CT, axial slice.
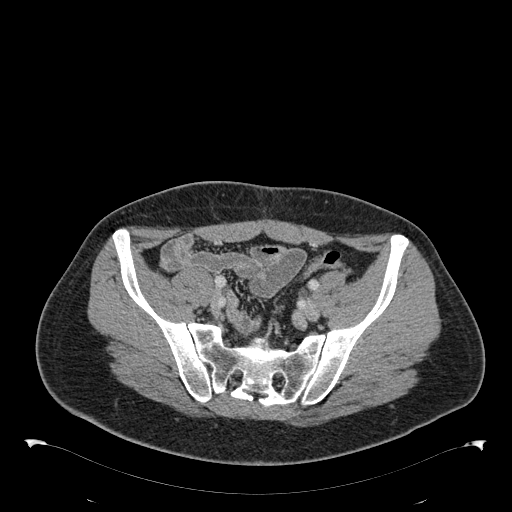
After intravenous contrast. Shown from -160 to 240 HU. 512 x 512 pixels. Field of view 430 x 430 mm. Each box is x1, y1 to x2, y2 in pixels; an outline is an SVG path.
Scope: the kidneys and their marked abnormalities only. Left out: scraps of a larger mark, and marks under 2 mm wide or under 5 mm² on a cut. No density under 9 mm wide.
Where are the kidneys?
This slice is about 12 cm below the level of the kidneys and shows no kidney.
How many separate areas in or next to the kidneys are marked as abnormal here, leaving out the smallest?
None.